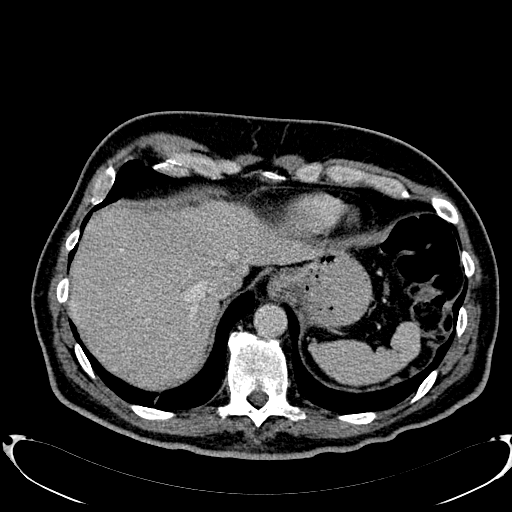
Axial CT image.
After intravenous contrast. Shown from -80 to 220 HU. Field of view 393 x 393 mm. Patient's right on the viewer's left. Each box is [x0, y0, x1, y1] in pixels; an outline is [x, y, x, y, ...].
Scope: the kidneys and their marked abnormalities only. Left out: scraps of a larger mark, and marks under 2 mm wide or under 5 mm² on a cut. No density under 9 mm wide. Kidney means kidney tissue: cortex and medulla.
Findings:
No kidney is on this slice, which lies about 5 cm above the level of the kidneys.